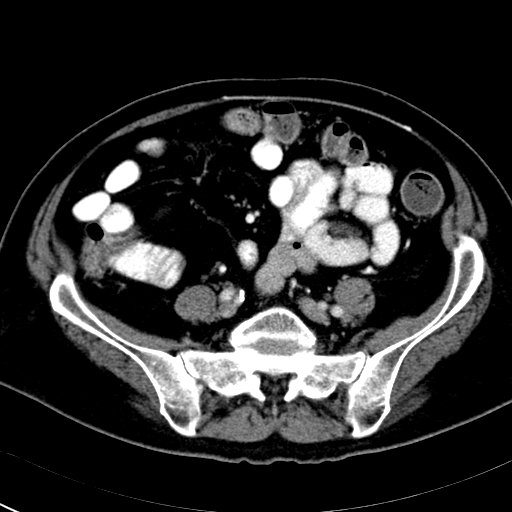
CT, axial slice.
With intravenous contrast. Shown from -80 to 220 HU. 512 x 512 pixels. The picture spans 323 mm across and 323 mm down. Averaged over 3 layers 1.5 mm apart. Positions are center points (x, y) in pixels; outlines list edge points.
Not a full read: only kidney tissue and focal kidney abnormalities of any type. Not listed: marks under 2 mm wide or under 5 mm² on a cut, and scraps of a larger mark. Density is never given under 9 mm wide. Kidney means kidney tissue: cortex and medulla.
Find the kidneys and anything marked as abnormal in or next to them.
No kidney is on this slice, which lies roughly 6 cm below the level of the kidneys.